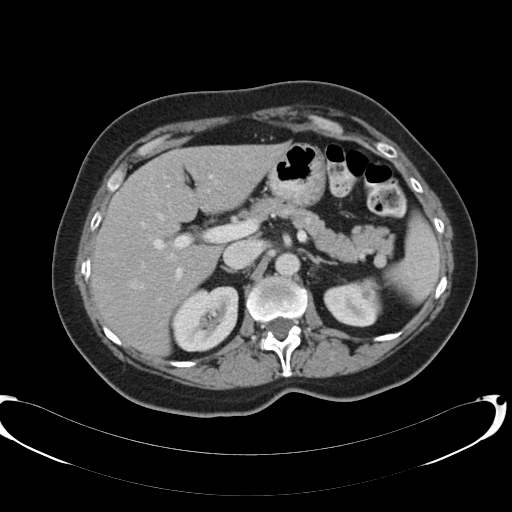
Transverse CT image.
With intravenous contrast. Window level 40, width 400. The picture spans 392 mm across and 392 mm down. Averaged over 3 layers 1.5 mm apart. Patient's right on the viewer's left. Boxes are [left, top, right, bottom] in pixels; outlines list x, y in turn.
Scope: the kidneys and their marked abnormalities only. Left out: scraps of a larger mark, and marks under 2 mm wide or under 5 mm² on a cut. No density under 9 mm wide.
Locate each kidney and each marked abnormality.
The right renal parenchyma is at [172, 285, 240, 354], at the level of its upper pole. Left kidney [322, 278, 381, 329], at the level of its upper pole.
No focal abnormality is marked in either kidney on this image.